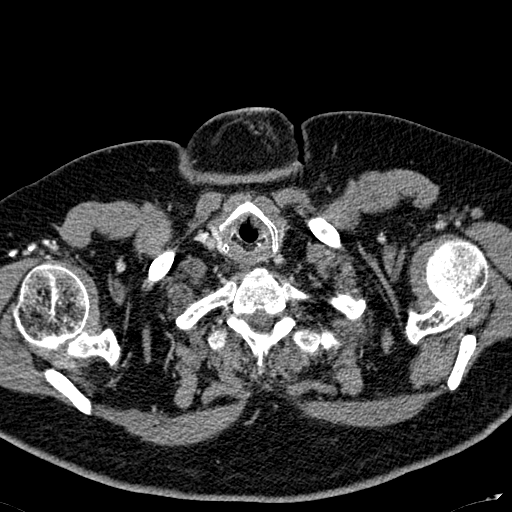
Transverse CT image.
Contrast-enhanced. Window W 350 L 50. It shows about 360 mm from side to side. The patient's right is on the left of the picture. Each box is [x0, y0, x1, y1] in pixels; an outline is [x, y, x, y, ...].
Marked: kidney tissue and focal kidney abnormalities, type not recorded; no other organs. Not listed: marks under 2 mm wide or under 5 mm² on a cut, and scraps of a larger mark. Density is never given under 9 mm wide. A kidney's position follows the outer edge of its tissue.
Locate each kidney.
No kidney is on this slice, which lies about 27 cm above the level of the kidneys.
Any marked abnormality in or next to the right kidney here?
No.
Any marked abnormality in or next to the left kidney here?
No.